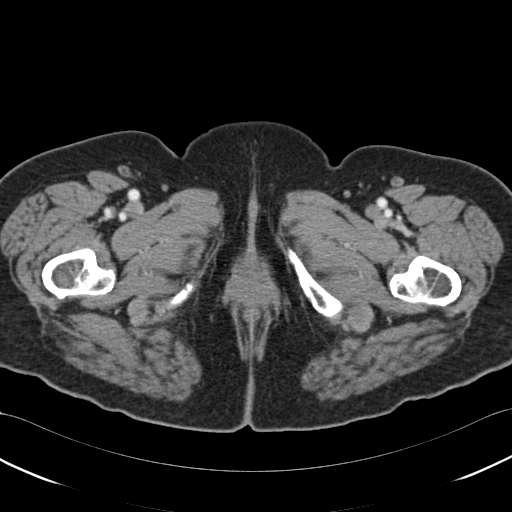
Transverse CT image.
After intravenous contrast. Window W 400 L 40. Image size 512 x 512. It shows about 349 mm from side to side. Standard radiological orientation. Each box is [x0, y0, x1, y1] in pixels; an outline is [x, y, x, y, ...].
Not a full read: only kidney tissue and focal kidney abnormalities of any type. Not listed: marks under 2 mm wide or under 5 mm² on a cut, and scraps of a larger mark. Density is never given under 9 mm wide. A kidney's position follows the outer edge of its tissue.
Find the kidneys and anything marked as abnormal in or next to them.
The slice lies below the level of the kidneys, by about 22 cm; no kidney tissue is cut.